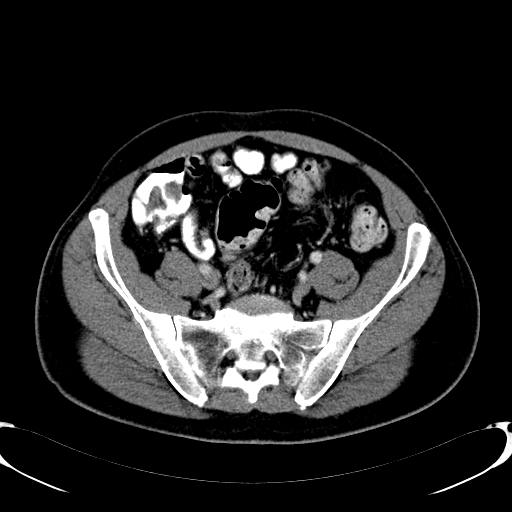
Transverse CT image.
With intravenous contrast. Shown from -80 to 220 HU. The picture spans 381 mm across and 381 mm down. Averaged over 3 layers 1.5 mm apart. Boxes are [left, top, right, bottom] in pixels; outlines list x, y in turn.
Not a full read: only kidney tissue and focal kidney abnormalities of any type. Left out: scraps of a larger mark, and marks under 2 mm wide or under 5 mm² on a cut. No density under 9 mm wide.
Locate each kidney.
No kidney is on this slice, which lies about 11 cm below the level of the kidneys.
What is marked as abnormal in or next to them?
None.